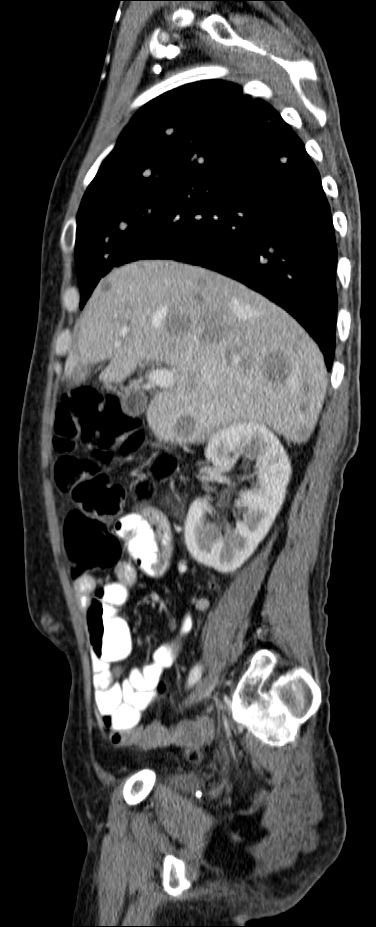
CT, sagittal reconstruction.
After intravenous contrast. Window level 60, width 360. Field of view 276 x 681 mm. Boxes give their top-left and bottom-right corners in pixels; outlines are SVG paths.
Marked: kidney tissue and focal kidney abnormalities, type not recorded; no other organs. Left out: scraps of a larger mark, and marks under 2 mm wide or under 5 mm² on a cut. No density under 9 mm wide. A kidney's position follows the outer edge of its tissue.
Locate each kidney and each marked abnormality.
Right kidney tissue: outline M238 424H259L271 431L284 449L290 464L291 474L287 481L288 485L284 491L283 502L277 511L274 521L266 533L265 537L257 545L250 557L244 563L236 568L233 572H220L216 568L203 564L194 559V557L187 549L184 532L190 508L193 502L196 500H207L213 504L214 511L207 515V518L210 522L230 523L234 527L236 524L239 515L242 513L237 508L236 498L238 496L241 497L243 493L254 488L257 485V468L249 458H239L236 461L235 465L221 468L210 461L206 455L207 446L215 435L230 426Z.
No lesion is recorded in the right kidney on this cut.